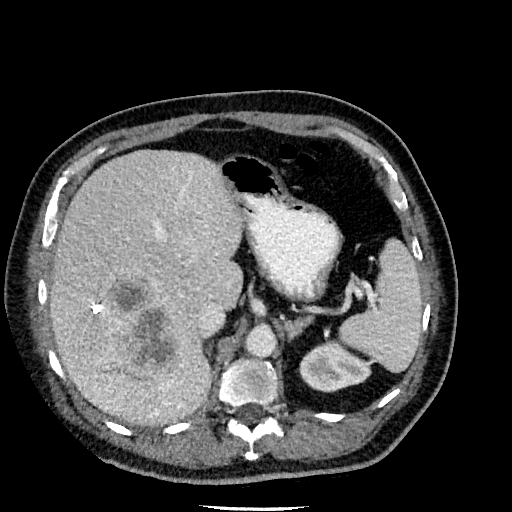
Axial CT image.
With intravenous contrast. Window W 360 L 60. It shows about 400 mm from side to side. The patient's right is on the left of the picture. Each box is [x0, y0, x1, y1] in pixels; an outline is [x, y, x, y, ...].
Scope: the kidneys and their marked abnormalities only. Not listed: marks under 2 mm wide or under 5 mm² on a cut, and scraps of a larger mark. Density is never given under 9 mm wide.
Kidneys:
No right kidney on this image. The left renal parenchyma is at [299, 342, 370, 393], at the level of its upper pole.
The left kidney shows no marked focal abnormality here.